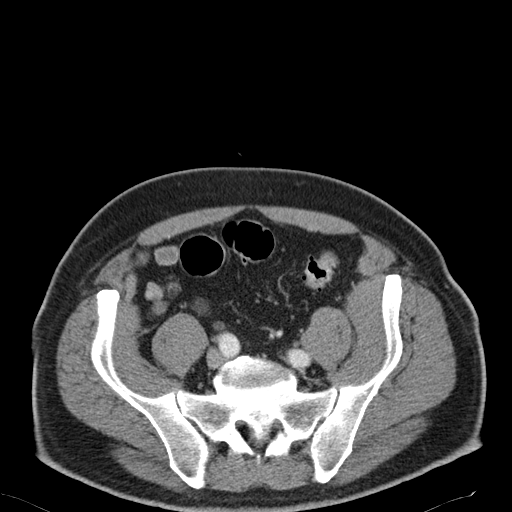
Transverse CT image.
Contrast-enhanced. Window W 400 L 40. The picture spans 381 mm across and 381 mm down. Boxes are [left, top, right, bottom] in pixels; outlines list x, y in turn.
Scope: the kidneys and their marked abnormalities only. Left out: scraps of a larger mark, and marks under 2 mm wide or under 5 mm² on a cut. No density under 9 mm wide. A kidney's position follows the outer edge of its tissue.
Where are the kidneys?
The slice lies below the level of the kidneys, by roughly 10 cm; no kidney tissue is cut.
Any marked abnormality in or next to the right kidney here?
No.
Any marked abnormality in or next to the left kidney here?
No.